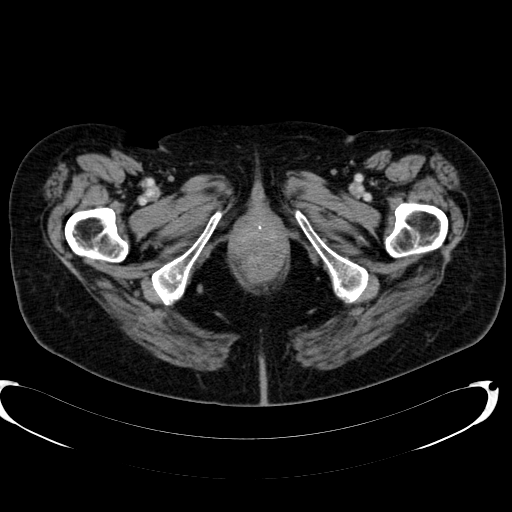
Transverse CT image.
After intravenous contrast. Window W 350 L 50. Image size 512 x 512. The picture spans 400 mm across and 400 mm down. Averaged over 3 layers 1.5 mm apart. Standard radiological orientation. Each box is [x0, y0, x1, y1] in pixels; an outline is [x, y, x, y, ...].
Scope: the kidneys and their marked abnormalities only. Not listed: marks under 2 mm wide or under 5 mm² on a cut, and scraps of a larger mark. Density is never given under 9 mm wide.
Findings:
This slice is about 19 cm below the level of the kidneys and shows no kidney.